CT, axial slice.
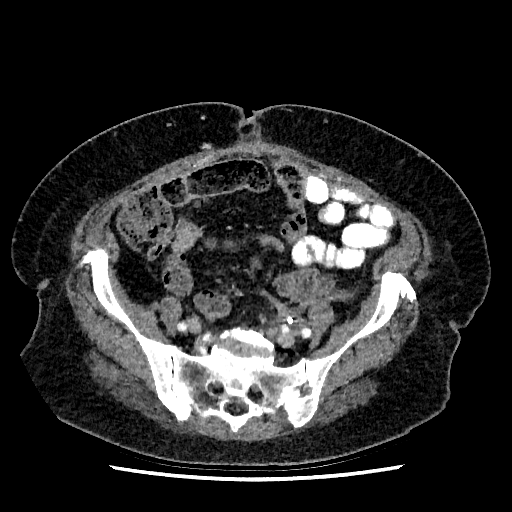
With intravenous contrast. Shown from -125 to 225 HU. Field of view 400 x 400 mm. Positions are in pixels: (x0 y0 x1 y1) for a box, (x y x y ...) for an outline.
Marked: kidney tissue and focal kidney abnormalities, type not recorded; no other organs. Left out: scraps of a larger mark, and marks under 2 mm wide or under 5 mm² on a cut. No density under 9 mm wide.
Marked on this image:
This slice is roughly 6 cm below the level of the kidneys and shows no kidney.